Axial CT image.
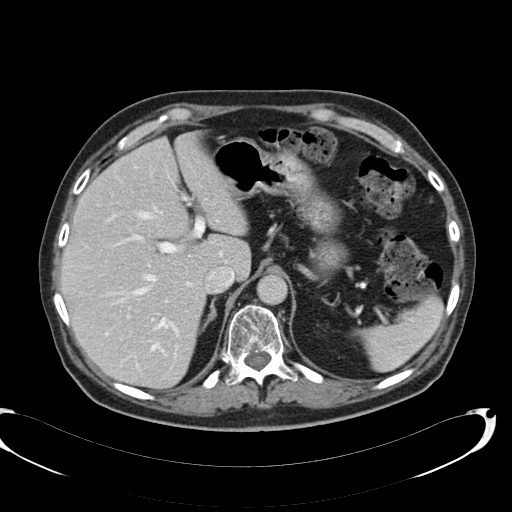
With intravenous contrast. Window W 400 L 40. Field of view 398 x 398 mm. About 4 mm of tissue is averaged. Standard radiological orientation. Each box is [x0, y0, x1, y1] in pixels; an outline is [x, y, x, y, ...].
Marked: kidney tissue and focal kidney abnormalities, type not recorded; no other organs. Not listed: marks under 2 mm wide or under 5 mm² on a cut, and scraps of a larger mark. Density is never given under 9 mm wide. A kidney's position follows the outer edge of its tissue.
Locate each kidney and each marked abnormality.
This slice is less than 3 cm above the level of the kidneys and shows no kidney.